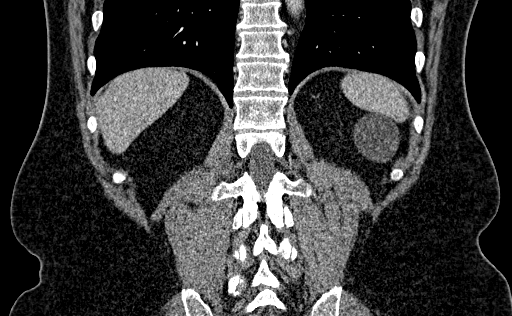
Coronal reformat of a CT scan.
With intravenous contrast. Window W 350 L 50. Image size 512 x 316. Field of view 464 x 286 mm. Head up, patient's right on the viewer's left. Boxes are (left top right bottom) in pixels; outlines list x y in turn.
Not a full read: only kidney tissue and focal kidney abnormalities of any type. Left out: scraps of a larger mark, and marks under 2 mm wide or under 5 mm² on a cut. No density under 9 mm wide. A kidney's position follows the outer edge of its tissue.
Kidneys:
The right kidney is not seen on this cut. No left kidney tissue is outlined on this cut, only the focal abnormality.
[{"finding": "focal abnormality", "kidney": "left", "size": "47 x 41 mm", "density": "average density 0 HU", "location": "outline (372 112 385 114 392 117 393 122 399 132 398 148 393 156 387 162 384 163 378 163 367 159 360 152 354 141 354 130 355 125 358 122 358 119)"}]